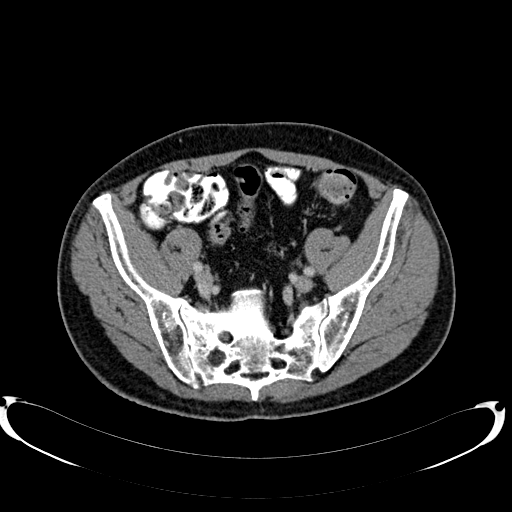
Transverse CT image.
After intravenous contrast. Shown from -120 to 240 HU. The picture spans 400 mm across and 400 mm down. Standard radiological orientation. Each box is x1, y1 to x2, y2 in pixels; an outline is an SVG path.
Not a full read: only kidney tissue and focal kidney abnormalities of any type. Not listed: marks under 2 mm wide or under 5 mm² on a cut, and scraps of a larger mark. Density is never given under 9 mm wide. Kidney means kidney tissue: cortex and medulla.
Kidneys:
This slice is about 9 cm below the level of the kidneys and shows no kidney.